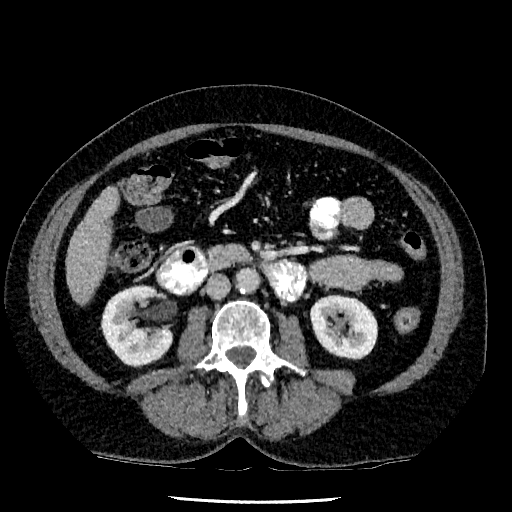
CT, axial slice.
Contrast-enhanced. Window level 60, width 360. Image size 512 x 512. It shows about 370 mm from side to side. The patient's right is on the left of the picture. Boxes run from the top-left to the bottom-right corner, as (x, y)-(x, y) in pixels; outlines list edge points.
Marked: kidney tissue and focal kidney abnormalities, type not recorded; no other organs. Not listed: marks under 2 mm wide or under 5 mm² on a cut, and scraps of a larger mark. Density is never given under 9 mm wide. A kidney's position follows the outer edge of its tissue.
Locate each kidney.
Right kidney (100, 284)-(173, 367); the slice crosses its middle third. Left kidney tissue: (308, 293)-(379, 360), at the level of its lower third.
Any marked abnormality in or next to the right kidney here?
No. No focal abnormality is marked in the right kidney on this image.
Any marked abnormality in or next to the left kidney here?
No. No focal lesion is recorded in the left kidney on this cut.